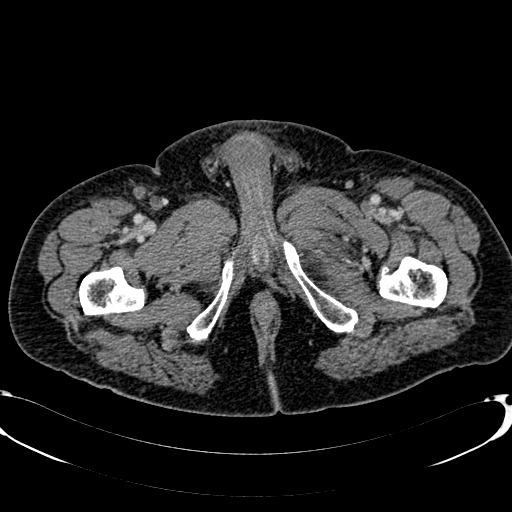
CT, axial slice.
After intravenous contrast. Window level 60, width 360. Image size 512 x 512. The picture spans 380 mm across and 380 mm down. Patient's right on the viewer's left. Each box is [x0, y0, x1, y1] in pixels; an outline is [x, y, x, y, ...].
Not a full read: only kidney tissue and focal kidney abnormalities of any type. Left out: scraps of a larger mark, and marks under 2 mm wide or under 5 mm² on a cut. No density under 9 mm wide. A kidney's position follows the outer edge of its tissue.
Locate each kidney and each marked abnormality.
No kidney is on this slice, which lies roughly 23 cm below the level of the kidneys.